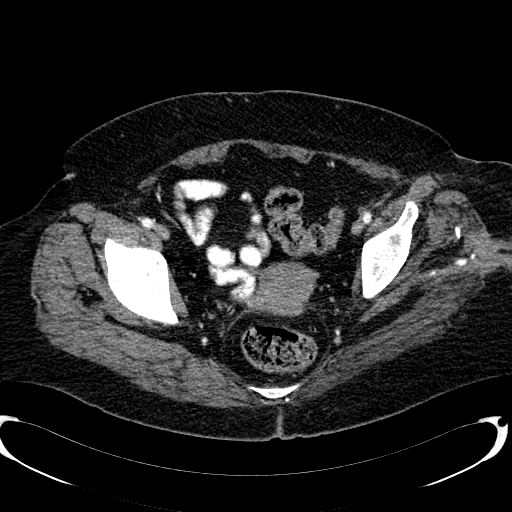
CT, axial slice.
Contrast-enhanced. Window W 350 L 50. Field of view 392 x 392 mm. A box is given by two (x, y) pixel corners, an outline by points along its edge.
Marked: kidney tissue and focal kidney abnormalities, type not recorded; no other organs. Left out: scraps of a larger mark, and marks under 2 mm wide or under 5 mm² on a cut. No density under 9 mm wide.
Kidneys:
The slice lies below the level of the kidneys, by roughly 16 cm; no kidney tissue is cut.